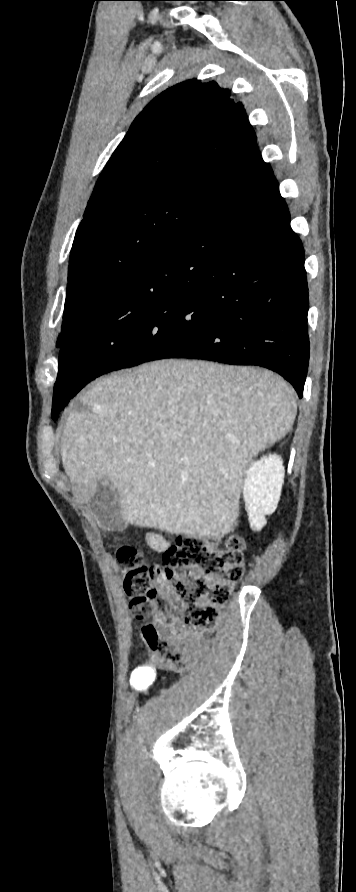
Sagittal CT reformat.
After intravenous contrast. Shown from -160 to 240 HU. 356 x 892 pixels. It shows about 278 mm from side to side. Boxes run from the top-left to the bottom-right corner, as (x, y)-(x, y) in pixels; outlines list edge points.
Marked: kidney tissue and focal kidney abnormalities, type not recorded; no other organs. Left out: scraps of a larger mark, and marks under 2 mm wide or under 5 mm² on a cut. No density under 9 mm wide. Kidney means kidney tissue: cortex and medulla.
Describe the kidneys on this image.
Right kidney (242, 452)-(286, 533).
The right kidney shows no marked focal abnormality here.